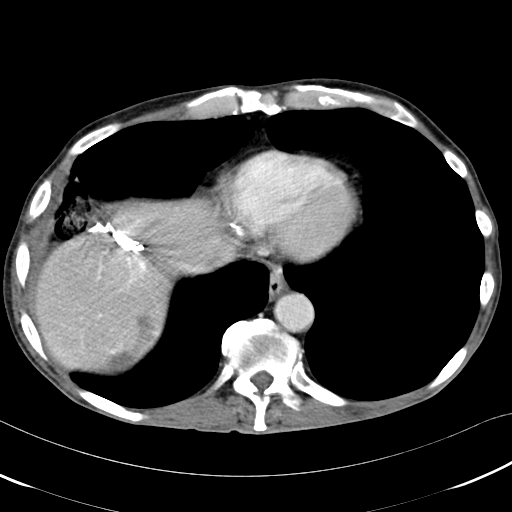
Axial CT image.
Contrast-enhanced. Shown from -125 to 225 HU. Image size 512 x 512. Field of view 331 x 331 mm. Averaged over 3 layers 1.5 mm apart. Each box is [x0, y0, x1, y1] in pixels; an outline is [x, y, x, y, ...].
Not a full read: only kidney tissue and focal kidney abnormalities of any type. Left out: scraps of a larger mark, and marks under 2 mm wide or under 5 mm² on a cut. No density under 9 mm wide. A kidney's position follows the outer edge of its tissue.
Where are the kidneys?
No kidney is on this slice, which lies roughly 3 cm above the level of the kidneys.
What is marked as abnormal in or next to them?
None.